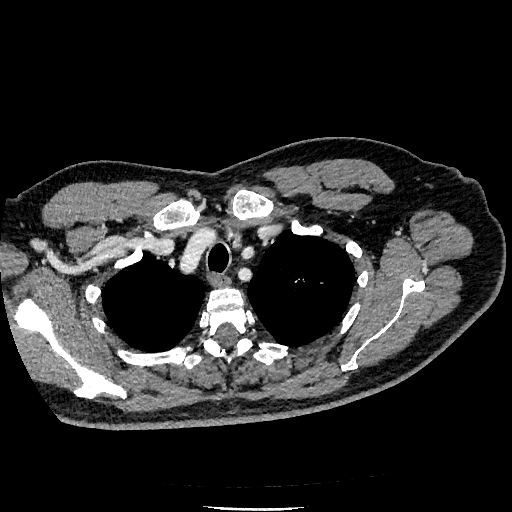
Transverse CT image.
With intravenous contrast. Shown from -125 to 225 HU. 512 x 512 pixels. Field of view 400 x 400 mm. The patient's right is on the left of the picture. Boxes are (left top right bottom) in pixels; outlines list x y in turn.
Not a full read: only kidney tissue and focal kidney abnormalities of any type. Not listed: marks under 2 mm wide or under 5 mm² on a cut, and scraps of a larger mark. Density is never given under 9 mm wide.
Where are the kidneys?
This slice is about 21 cm above the level of the kidney and shows no kidney.
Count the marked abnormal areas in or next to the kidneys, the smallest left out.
None.